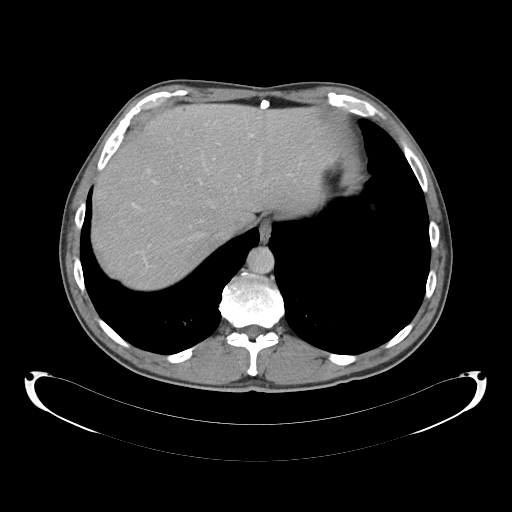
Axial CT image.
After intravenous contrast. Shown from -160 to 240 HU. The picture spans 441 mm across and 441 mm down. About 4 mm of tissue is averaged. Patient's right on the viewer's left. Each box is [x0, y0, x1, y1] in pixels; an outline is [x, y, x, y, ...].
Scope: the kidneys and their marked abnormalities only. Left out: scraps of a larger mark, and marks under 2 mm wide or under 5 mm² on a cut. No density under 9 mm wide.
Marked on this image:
No kidney is on this slice, which lies roughly 4 cm above the level of the kidneys.